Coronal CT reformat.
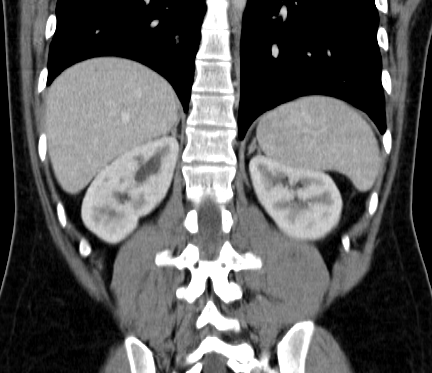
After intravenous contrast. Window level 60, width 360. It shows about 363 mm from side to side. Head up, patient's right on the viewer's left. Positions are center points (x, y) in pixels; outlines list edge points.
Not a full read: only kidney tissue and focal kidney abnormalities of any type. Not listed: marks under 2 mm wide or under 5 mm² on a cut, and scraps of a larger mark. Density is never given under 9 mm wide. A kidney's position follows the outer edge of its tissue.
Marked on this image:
Right kidney tissue: outline (165, 137) (175, 138) (179, 150) (175, 170) (164, 199) (150, 214) (148, 214) (144, 218) (139, 219) (137, 226) (125, 239) (116, 244) (110, 244) (103, 241) (92, 231) (89, 230) (89, 228) (84, 224) (81, 218) (82, 204) (94, 178) (103, 168) (129, 151) (154, 140). Left kidney tissue: outline (258, 155) (267, 157) (272, 161) (277, 161) (280, 164) (286, 166) (292, 166) (295, 168) (303, 168) (308, 170) (317, 170) (328, 174) (337, 186) (342, 200) (339, 223) (331, 233) (317, 241) (304, 241) (301, 239) (289, 237) (279, 230) (275, 222) (265, 211) (262, 205) (259, 203) (257, 195) (253, 188) (252, 179) (250, 175) (250, 161) (252, 157).
No lesion is recorded in either kidney on this cut.